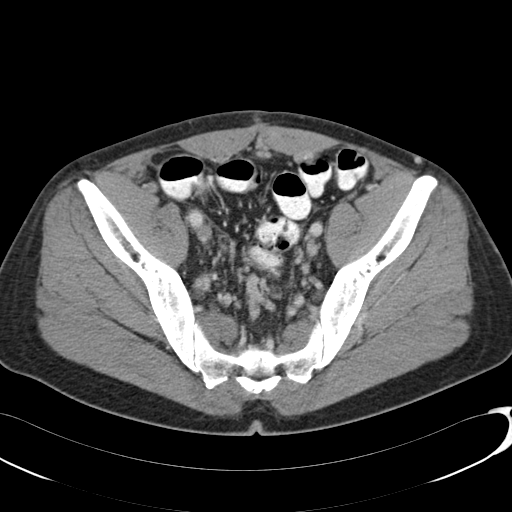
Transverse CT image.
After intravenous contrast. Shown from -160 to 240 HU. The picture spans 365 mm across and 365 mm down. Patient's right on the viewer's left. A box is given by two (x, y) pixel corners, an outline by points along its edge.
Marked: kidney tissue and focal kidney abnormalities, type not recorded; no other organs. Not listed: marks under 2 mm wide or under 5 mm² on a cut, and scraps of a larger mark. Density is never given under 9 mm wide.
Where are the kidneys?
No kidney is on this slice, which lies roughly 13 cm below the level of the kidneys.
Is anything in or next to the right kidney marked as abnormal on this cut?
No.
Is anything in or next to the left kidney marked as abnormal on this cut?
No.